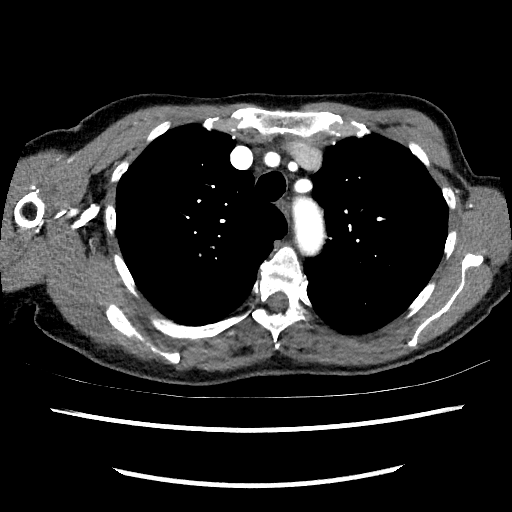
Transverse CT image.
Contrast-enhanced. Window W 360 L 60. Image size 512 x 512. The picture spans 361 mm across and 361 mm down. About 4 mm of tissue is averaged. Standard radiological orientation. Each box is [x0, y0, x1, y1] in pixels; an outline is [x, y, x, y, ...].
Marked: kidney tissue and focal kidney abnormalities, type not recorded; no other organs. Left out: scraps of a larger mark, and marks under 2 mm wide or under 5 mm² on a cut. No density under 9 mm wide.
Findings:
The slice lies above the level of the kidneys, by roughly 17 cm; no kidney tissue is cut.